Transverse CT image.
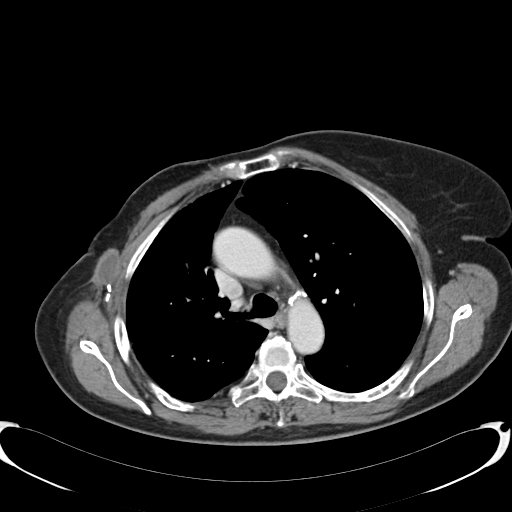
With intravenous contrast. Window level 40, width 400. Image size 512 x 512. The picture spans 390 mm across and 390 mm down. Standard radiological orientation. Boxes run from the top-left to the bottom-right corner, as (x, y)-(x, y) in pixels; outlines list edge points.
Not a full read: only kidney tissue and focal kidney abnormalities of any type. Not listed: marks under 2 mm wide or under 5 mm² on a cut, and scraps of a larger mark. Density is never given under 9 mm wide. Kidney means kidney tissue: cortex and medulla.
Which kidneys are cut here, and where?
No kidney is on this slice, which lies roughly 18 cm above the level of the kidney.
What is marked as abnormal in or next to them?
None.